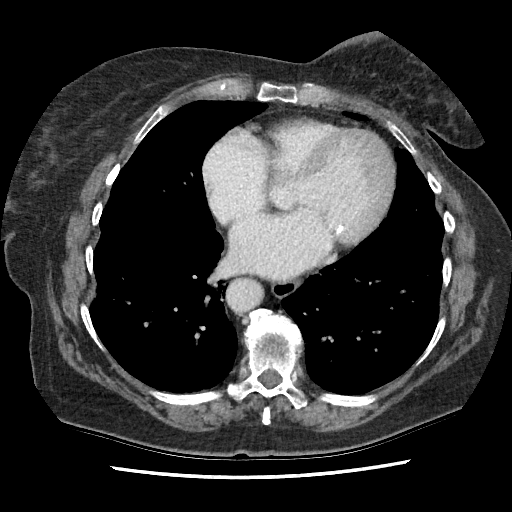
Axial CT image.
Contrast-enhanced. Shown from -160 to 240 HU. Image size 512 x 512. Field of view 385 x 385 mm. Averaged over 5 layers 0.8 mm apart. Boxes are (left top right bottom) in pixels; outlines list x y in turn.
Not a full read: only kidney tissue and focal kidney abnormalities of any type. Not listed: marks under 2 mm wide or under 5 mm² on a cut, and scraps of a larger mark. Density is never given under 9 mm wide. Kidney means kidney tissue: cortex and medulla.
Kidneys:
No kidney is on this slice, which lies about 3 cm above the level of the kidneys.